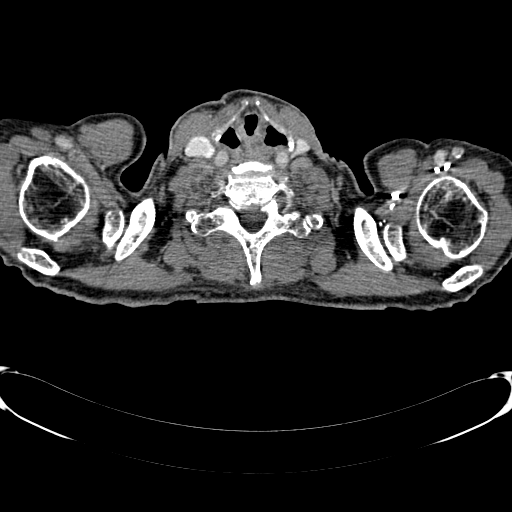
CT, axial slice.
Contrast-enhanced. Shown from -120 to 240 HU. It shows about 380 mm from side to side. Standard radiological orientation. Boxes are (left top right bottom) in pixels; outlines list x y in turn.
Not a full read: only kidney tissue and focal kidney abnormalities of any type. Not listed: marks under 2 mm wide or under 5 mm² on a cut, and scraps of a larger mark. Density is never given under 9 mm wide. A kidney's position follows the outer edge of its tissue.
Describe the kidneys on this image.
No kidney is on this slice, which lies about 29 cm above the level of the kidneys.